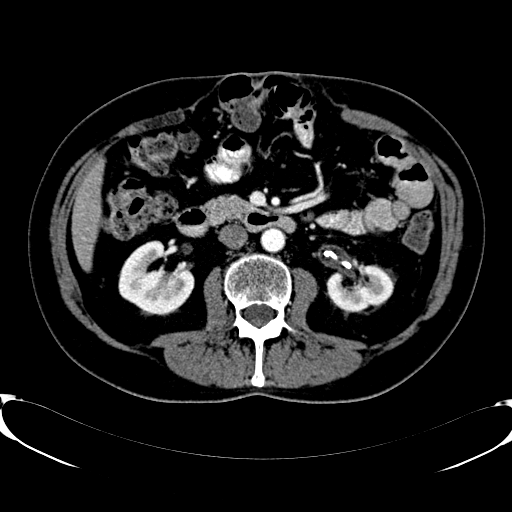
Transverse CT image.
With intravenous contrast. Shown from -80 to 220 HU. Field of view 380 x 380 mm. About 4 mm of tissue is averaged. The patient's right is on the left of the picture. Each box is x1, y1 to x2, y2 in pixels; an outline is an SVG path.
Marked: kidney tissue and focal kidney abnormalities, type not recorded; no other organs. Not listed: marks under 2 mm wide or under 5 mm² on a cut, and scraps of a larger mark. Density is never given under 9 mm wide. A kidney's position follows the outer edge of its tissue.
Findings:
Right kidney tissue: outline M152 241H159L162 243L163 255L148 265L147 271L149 274H150L151 272H159L163 275L164 278H166L167 276L173 275L175 272L189 271L194 278V287L190 293L189 298L185 301L183 305L180 306L177 310L172 311L170 314H148L146 311L140 309L134 303L129 302L127 299H125L119 292L121 269L123 268L125 261L131 256L136 249Z, cut through its interpolar region. Left kidney tissue: outline M364 265H377L378 267L383 269L385 273L392 279V295L389 297L387 302L380 306H370L368 309L362 311L342 310L340 307L335 305L331 300L327 292V280L330 278V276L334 274H341L343 285L350 291H353L356 288L364 287L369 282L367 277L361 272V268Z.
No focal abnormality is recorded in either kidney on this cut.